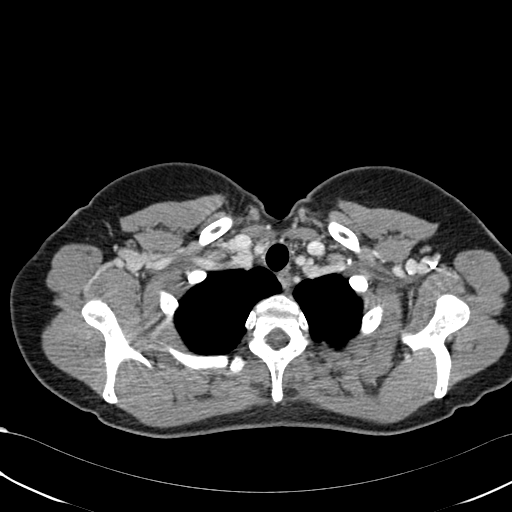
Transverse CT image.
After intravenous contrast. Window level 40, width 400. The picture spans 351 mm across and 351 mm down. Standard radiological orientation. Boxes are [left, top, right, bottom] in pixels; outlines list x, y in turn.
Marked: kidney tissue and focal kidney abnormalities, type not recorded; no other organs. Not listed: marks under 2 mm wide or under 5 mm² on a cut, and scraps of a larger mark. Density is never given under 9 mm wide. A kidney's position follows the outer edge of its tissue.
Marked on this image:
This slice is roughly 21 cm above the level of the kidneys and shows no kidney.